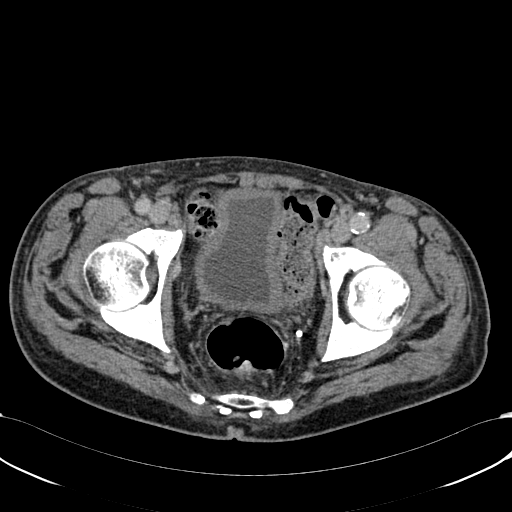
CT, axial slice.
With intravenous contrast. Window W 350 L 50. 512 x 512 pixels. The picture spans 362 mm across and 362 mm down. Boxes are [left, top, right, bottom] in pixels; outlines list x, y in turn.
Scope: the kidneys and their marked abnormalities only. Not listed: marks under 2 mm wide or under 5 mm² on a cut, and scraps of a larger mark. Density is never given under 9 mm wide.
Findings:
No kidney is on this slice, which lies roughly 15 cm below the level of the kidneys.